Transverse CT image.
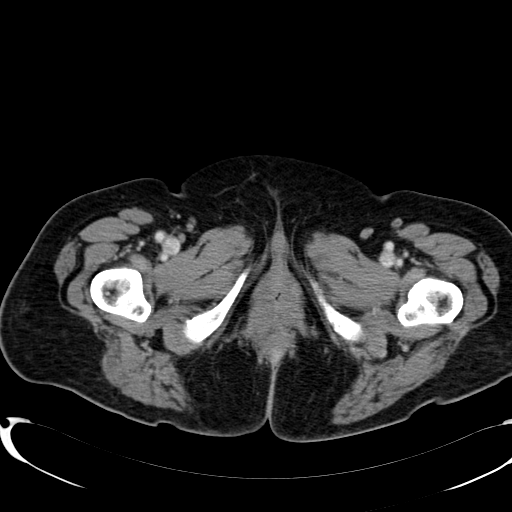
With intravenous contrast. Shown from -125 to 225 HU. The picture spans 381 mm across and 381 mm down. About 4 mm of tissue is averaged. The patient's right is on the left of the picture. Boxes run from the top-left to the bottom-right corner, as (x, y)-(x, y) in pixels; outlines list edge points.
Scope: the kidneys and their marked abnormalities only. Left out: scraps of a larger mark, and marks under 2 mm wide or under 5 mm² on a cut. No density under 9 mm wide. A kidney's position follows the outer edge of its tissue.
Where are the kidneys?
This slice is roughly 21 cm below the level of the kidneys and shows no kidney.
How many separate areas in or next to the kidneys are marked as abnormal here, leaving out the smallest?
None.